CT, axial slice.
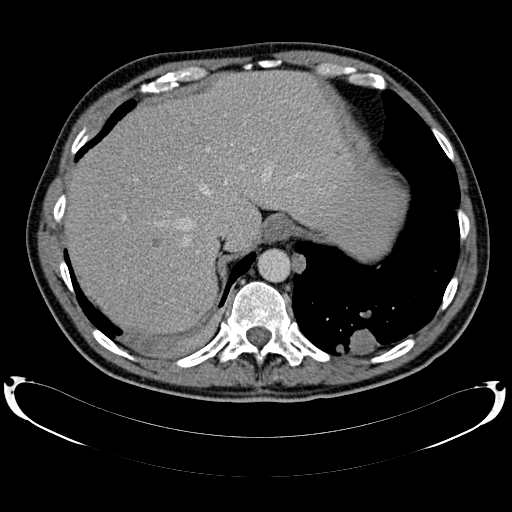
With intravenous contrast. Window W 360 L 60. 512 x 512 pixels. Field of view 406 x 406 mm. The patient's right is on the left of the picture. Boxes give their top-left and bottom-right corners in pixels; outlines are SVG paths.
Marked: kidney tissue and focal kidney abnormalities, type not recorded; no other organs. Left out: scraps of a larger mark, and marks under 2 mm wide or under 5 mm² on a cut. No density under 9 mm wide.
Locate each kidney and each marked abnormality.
The slice lies above the level of the kidneys, by about 3 cm; no kidney tissue is cut.